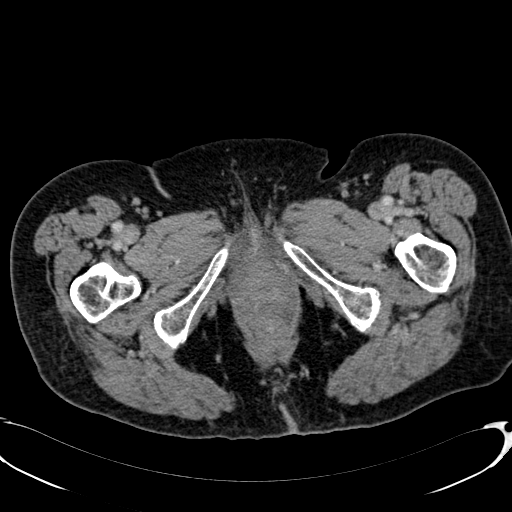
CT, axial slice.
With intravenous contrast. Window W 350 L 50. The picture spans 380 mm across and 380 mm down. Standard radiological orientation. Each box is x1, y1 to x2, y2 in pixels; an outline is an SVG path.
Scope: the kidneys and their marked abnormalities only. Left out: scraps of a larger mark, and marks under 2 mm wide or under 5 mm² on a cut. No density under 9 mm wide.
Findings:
No kidney is on this slice, which lies roughly 18 cm below the level of the kidneys.